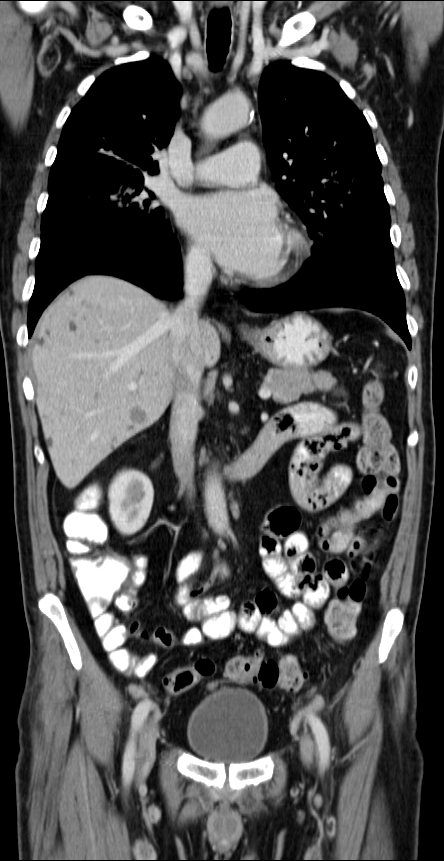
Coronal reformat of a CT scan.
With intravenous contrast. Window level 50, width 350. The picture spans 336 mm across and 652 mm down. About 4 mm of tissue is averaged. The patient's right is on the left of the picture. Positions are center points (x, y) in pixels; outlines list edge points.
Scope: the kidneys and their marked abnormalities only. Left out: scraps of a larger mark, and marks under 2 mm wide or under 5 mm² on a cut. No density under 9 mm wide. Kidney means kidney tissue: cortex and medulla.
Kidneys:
Right kidney tissue: outline (127, 469) (141, 471) (147, 475) (152, 483) (153, 488) (153, 505) (149, 517) (144, 526) (136, 534) (133, 534) (131, 536) (121, 534) (112, 522) (108, 498) (108, 490) (112, 480) (118, 473) (121, 471) (125, 471). The left kidney is not seen on this cut.
No focal lesion is recorded in the right kidney on this cut.